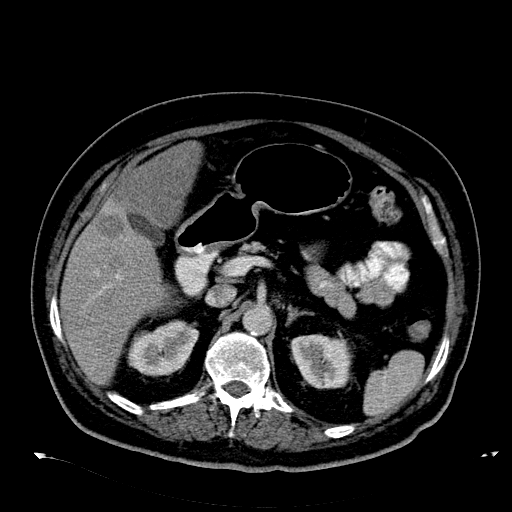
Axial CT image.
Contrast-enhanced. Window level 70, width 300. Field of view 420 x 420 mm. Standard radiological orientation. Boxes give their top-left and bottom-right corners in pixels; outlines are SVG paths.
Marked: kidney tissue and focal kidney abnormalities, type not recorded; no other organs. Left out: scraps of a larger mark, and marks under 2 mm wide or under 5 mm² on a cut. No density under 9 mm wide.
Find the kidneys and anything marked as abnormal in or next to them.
The right renal parenchyma is at x1=127 y1=320 x2=201 y2=377, at the level of its upper pole. The left renal parenchyma is at x1=289 y1=333 x2=352 y2=391; the slice crosses its upper pole.
Left renal lesion, at x1=321 y1=381 x2=326 y2=387; smaller than 5 mm in this plane.